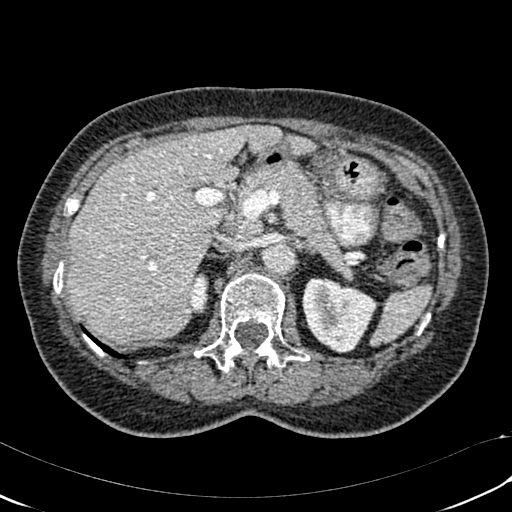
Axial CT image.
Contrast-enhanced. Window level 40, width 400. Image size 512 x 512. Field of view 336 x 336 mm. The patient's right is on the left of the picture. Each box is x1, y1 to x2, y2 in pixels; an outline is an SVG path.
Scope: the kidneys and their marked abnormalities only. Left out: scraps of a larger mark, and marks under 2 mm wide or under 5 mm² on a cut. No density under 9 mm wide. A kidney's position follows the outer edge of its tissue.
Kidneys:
The right renal parenchyma is at x1=189 y1=273 x2=209 y2=316, cut through its upper pole. Left kidney x1=301 y1=277 x2=377 y2=354, at the level of its upper pole.
No focal abnormality is marked in either kidney on this image.